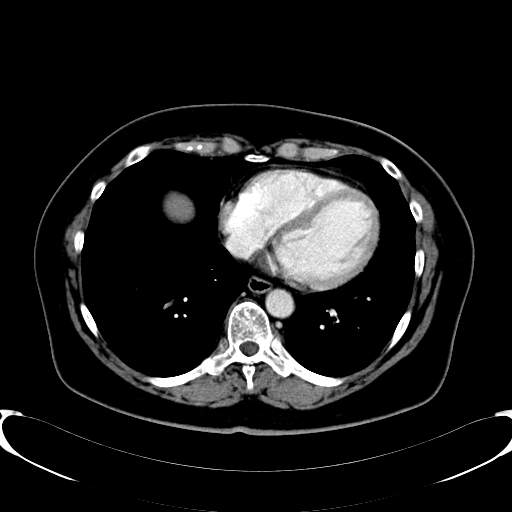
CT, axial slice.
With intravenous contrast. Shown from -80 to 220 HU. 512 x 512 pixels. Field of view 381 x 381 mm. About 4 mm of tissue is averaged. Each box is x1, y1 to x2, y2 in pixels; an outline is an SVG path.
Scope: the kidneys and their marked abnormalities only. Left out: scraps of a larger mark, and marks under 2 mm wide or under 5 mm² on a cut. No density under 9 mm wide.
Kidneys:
No kidney is on this slice, which lies roughly 9 cm above the level of the kidneys.